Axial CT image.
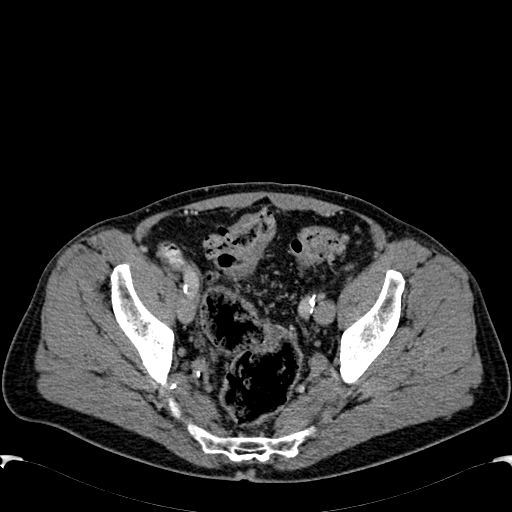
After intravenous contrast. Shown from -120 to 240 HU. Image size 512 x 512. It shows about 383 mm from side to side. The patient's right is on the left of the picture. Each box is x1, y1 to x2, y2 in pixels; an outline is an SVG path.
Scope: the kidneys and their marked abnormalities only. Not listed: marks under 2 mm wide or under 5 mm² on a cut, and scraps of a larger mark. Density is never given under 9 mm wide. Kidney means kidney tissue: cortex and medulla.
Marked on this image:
No kidney is on this slice, which lies about 12 cm below the level of the kidneys.